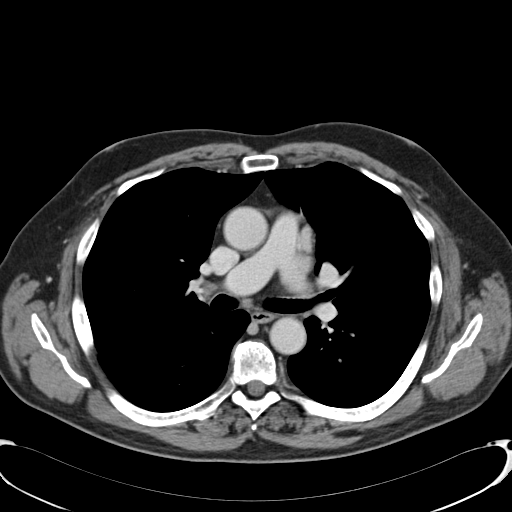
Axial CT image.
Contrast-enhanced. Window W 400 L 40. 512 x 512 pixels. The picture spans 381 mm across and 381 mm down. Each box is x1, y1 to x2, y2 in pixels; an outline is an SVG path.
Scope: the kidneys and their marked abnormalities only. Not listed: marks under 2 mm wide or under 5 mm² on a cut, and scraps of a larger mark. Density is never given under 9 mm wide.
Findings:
No kidney is on this slice, which lies roughly 18 cm above the level of the kidneys.